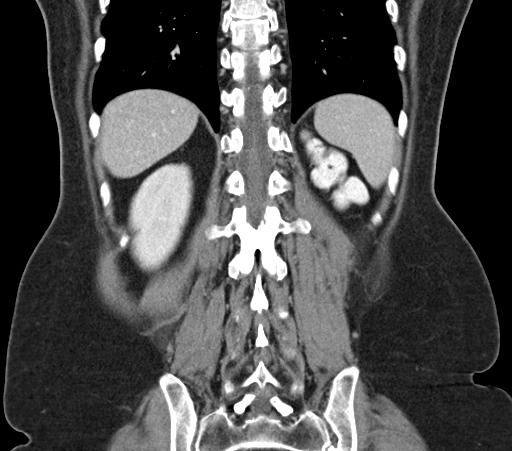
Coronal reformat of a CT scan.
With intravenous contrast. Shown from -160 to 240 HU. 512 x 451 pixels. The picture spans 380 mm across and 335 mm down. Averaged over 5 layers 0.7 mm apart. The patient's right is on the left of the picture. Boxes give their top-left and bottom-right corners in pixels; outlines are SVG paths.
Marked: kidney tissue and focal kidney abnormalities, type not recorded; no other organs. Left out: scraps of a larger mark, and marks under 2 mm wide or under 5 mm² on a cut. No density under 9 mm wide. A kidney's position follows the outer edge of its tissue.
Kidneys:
The right renal parenchyma is at x1=127 y1=162 x2=196 y2=271. The left kidney is not seen on this cut.
No focal abnormality is marked in the right kidney on this image.